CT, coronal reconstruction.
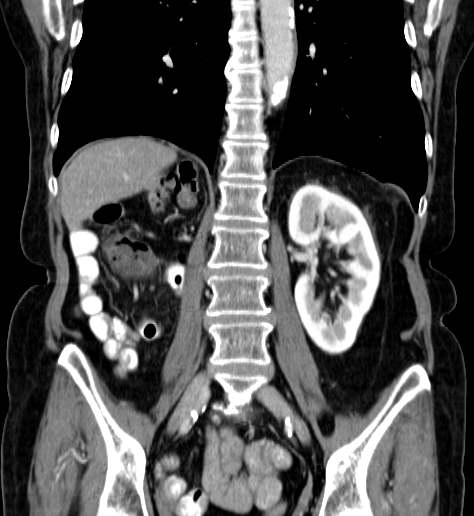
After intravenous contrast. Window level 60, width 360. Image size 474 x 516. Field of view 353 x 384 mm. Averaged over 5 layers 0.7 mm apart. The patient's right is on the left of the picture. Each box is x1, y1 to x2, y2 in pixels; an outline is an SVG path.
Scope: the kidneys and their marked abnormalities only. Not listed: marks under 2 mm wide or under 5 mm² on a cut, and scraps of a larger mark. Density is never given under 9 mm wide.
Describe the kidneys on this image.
There is no right kidney. The left renal parenchyma is at x1=287 y1=181 x2=382 y2=356.
No focal abnormality is recorded in the left kidney on this cut.